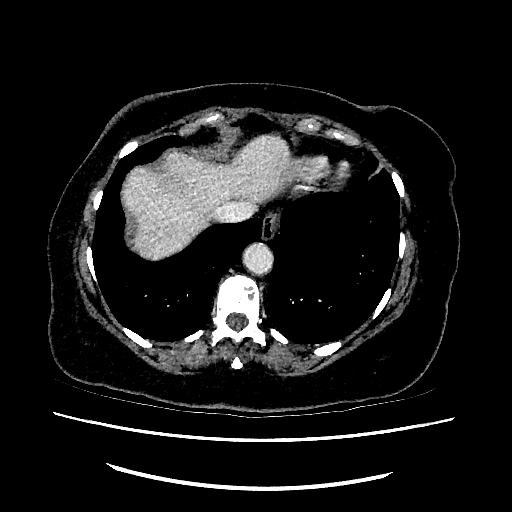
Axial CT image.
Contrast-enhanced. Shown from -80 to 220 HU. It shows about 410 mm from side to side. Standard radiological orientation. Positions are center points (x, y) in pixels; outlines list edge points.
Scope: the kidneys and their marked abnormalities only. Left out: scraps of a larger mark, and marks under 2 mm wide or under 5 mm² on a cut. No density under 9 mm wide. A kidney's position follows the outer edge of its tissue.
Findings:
The slice lies above the level of the kidneys, by about 4 cm; no kidney tissue is cut.